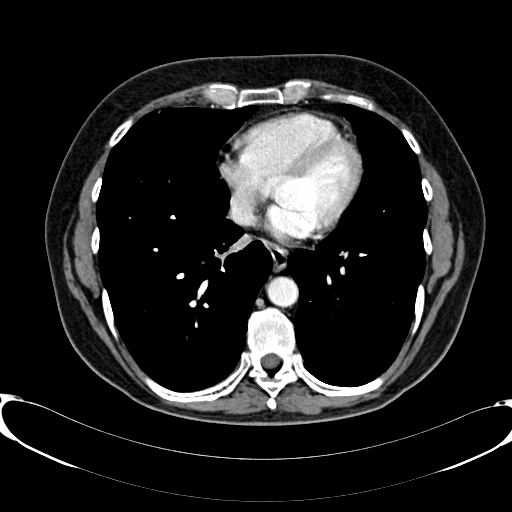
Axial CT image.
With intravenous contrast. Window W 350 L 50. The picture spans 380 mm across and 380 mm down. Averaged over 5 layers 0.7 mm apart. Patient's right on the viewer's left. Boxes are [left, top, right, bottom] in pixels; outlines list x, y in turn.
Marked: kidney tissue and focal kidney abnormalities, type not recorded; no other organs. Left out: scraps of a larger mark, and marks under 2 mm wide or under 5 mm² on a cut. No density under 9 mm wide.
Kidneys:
The slice lies above the level of the kidneys, by roughly 12 cm; no kidney tissue is cut.